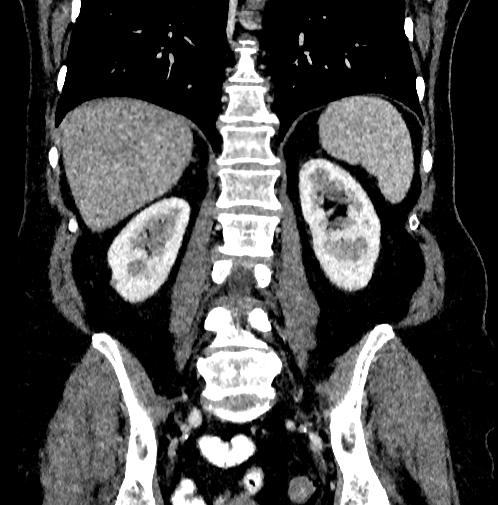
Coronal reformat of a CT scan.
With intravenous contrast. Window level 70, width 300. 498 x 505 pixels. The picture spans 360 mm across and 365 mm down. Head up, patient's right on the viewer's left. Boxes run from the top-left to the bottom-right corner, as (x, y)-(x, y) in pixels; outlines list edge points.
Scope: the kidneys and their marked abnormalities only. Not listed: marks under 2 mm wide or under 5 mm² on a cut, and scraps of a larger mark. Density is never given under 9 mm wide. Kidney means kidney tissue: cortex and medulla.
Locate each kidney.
Right kidney tissue: outline (168, 198) (183, 198) (187, 202) (190, 206) (188, 224) (176, 252) (175, 259) (161, 284) (147, 297) (139, 301) (132, 301) (120, 292) (118, 292) (112, 284) (113, 273) (111, 271) (111, 266) (108, 261) (109, 250) (124, 227) (131, 220) (145, 209). Left kidney tissue: outline (317, 158) (324, 158) (333, 164) (341, 166) (354, 178) (356, 183) (365, 191) (367, 196) (371, 200) (379, 222) (380, 229) (378, 260) (367, 285) (355, 291) (337, 285) (329, 278) (320, 261) (317, 258) (317, 254) (314, 250) (314, 238) (312, 235) (312, 231) (310, 226) (306, 222) (306, 219) (302, 211) (302, 201) (299, 192) (301, 188) (301, 169) (306, 162).
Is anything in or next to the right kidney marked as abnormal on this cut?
No. No focal abnormality is recorded in the right kidney on this cut.
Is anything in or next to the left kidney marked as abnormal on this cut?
No. No focal abnormality is marked in the left kidney on this image.